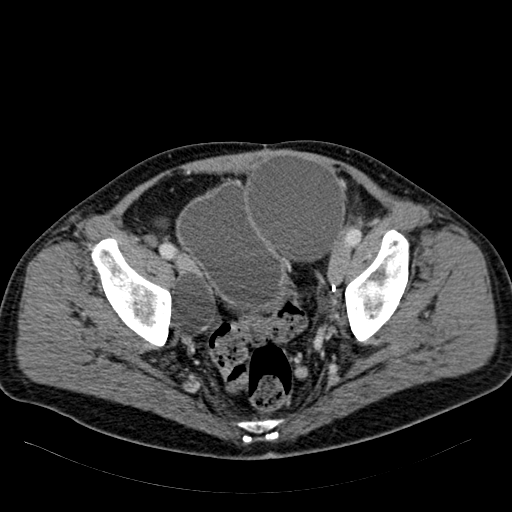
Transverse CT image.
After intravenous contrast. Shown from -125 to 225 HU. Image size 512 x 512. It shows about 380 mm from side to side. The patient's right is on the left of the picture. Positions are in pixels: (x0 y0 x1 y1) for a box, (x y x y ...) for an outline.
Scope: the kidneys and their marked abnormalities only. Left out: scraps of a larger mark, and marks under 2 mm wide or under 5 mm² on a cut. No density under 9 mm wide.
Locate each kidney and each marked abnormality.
This slice is roughly 12 cm below the level of the kidneys and shows no kidney.